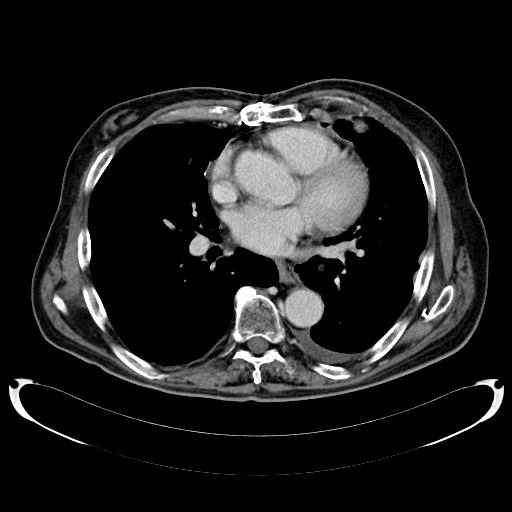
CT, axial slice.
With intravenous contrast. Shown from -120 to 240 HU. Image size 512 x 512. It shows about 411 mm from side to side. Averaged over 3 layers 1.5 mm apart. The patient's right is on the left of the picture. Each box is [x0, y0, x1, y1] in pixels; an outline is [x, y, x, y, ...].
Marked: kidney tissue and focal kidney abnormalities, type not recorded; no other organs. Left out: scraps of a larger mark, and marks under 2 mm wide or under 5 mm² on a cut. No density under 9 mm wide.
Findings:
The slice lies above the level of the kidneys, by roughly 12 cm; no kidney tissue is cut.